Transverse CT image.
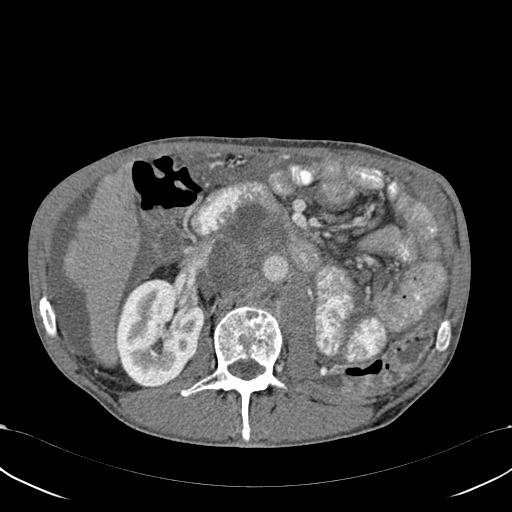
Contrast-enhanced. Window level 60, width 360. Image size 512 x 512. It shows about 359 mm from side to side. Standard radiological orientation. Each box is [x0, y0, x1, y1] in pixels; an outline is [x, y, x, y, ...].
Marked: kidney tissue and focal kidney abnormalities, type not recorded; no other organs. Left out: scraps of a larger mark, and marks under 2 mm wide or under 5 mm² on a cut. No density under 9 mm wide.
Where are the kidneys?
Right kidney tissue: [115, 278, 206, 389], at the level of its middle third. There is no left kidney.
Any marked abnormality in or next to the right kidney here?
No. No lesion is recorded in the right kidney on this cut.
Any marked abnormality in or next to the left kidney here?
No.